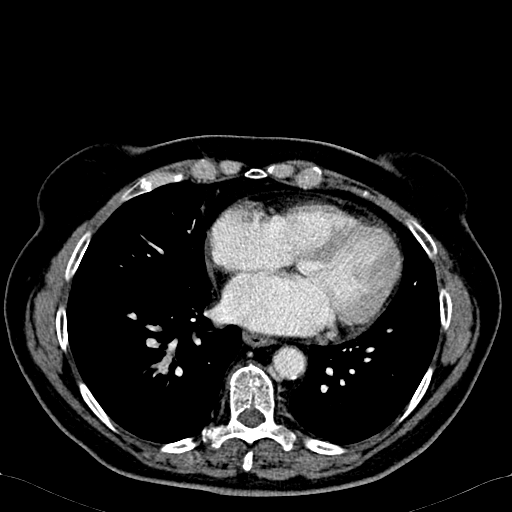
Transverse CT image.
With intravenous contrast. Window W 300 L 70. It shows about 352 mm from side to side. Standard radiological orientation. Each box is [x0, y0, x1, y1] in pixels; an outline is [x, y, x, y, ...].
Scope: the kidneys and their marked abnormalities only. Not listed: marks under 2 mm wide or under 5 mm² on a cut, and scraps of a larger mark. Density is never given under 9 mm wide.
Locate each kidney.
This slice is roughly 10 cm above the level of the kidney and shows no kidney.
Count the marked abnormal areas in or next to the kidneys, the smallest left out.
None.